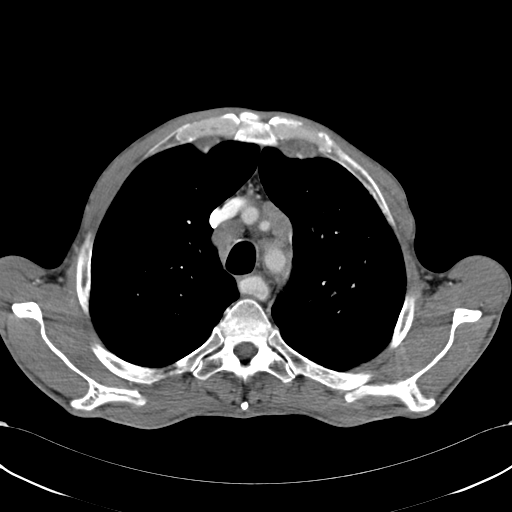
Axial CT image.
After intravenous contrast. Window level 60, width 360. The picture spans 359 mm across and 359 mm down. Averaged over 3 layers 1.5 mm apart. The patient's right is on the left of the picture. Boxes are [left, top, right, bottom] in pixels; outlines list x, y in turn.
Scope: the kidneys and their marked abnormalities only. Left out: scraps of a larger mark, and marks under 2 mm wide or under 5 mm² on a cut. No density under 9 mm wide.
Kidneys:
No kidney is on this slice, which lies about 25 cm above the level of the kidney.